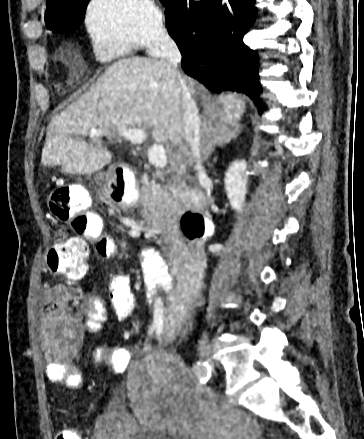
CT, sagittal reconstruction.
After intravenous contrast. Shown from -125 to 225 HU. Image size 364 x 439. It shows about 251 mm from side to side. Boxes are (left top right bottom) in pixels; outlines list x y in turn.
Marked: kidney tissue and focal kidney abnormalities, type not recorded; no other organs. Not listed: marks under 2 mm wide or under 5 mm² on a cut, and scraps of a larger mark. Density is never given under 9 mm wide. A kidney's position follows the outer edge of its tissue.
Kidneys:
The right renal parenchyma is at (224 160 252 211).
The right kidney shows no marked lesion here.